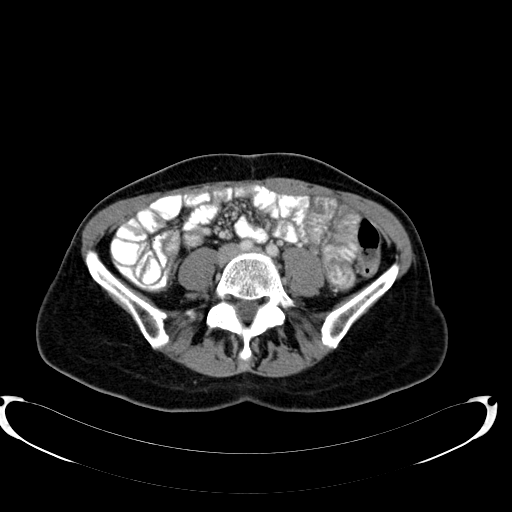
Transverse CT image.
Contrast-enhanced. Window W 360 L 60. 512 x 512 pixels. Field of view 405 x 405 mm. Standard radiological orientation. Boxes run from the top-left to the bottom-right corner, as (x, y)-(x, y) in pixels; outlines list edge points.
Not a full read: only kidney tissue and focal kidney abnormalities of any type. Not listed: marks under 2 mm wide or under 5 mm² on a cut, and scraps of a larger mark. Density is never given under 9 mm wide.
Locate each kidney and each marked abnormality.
The slice lies below the level of the kidney, by about 4 cm; no kidney tissue is cut.